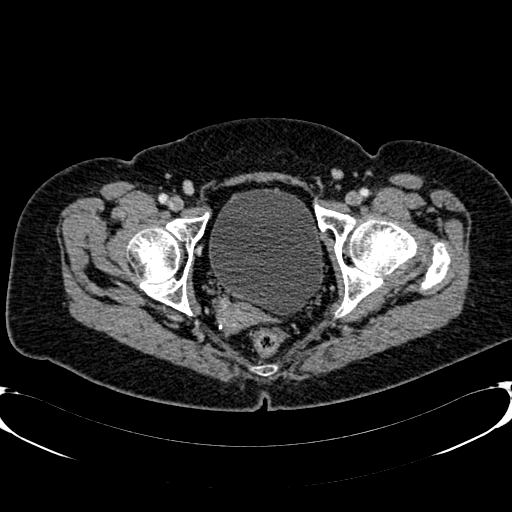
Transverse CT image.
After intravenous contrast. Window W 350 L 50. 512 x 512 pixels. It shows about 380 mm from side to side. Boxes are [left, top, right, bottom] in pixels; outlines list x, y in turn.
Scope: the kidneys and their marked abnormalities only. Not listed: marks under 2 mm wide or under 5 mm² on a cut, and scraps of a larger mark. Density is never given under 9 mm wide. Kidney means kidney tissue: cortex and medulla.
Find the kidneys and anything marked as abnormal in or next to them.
No kidney is on this slice, which lies about 15 cm below the level of the kidney.